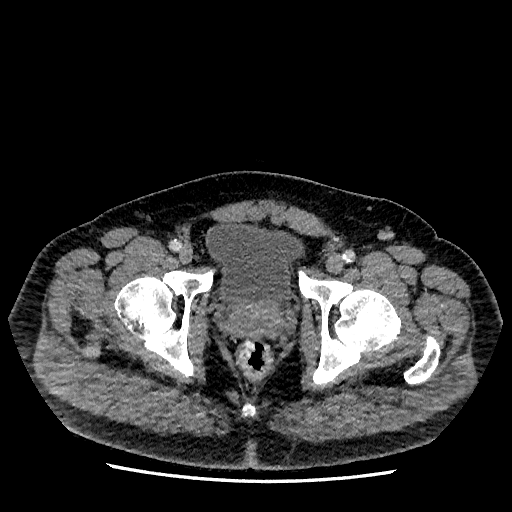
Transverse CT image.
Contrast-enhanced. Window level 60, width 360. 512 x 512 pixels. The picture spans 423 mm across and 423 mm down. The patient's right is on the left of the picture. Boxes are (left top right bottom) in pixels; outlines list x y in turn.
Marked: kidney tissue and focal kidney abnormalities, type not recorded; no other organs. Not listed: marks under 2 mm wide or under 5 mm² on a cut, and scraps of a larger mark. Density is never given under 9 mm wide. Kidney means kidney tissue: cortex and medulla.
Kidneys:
No kidney is on this slice, which lies roughly 14 cm below the level of the kidneys.